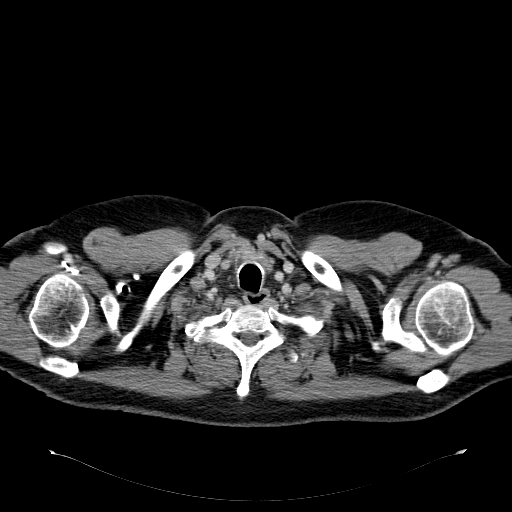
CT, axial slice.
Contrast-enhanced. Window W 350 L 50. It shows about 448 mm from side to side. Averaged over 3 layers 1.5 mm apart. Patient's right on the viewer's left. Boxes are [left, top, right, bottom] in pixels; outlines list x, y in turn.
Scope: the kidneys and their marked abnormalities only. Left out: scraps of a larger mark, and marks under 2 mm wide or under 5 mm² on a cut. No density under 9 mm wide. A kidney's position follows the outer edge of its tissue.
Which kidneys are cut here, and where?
This slice is about 29 cm above the level of the kidneys and shows no kidney.
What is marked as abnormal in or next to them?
None.